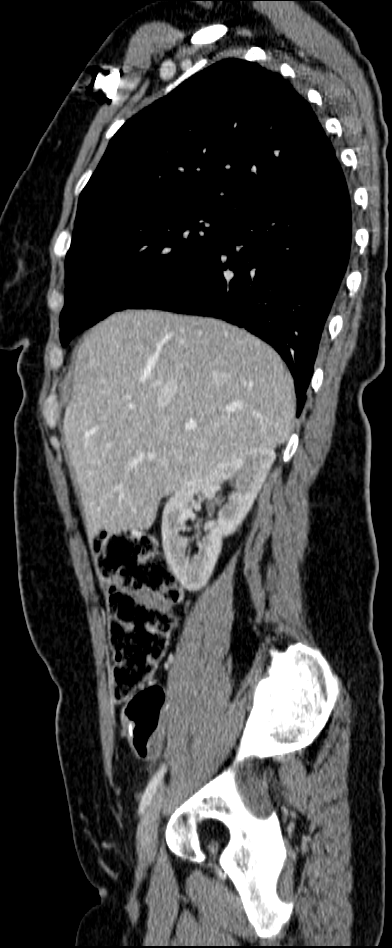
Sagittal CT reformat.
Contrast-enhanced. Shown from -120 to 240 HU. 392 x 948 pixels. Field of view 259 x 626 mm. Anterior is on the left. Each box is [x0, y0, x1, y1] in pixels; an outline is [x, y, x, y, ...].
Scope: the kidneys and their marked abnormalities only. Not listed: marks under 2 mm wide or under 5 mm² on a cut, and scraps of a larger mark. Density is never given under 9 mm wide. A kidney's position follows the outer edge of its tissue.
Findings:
The right renal parenchyma is at [160, 446, 278, 593].
The right kidney shows no marked focal lesion here.